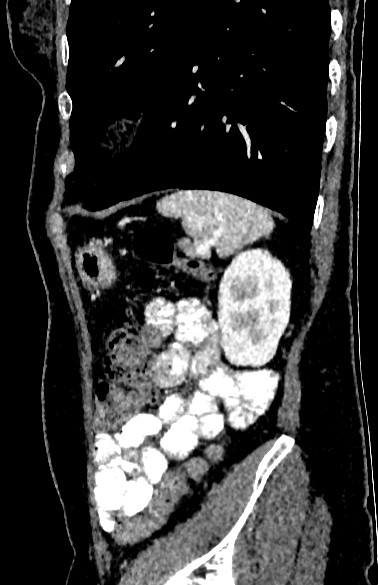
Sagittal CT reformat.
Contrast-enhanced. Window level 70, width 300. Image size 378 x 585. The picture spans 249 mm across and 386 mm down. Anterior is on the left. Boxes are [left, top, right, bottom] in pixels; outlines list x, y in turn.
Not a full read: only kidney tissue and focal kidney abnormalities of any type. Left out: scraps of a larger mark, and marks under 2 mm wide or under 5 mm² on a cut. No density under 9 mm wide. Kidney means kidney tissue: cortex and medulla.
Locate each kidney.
Left kidney tissue: [216, 248, 293, 369].
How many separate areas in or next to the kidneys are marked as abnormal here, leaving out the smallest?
None.
No focal abnormality is recorded in the left kidney on this cut.